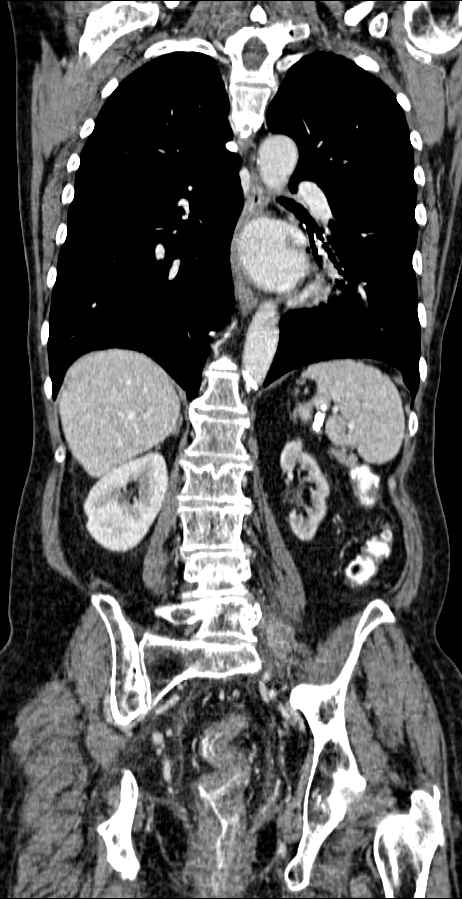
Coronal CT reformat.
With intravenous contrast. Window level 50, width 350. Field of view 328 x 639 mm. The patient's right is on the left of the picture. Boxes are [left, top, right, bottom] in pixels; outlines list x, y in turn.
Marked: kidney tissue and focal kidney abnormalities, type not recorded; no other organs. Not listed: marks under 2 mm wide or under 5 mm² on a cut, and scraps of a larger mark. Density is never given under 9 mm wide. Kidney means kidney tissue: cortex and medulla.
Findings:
Right kidney tissue: [83, 452, 170, 553]. Left kidney tissue: [278, 439, 330, 542].
No focal abnormality is marked in either kidney on this image.